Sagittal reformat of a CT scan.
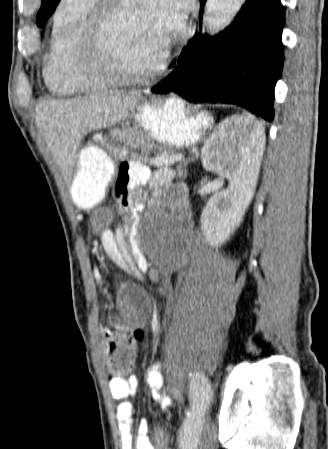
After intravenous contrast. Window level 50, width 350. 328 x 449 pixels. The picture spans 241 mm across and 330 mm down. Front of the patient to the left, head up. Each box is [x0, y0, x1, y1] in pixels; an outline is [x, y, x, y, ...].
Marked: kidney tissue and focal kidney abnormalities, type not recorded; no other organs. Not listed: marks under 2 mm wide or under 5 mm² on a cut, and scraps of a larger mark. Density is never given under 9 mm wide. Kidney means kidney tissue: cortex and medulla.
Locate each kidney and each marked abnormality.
Left kidney tissue: outline [234, 114, 252, 114, 255, 118, 259, 118, 262, 122, 265, 123, 263, 126, 265, 133, 265, 149, 261, 165, 259, 183, 255, 191, 255, 196, 244, 213, 238, 228, 231, 234, 229, 240, 223, 243, 222, 245, 216, 245, 214, 243, 208, 243, 203, 231, 201, 219, 205, 209, 209, 205, 212, 195, 223, 188, 228, 183, 228, 182, 224, 178, 220, 178, 206, 169, 201, 159, 201, 151, 204, 143, 206, 142, 212, 131, 226, 118].
No focal abnormality is marked in the left kidney on this image.